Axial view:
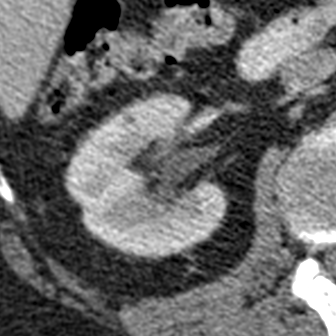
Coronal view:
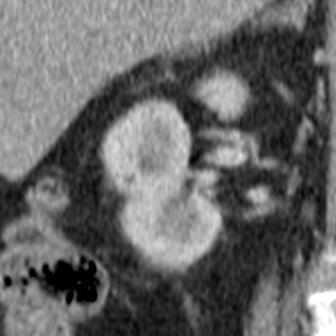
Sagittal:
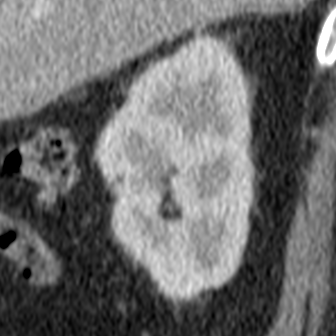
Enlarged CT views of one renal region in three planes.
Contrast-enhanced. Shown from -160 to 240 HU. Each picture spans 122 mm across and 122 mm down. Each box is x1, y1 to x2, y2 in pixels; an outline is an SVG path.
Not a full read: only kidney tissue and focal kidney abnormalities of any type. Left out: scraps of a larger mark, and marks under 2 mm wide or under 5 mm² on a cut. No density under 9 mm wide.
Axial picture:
Right kidney tissue: x1=65 y1=89 x2=227 y2=260, at the level of its middle third.
[{"finding": "lesion", "kidney": "right", "notes": "under 5 mm on this cut", "location": "x1=121 y1=111 x2=138 y2=126"}]
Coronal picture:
Right kidney tissue: in two parts, outline M153 100L164 101L174 107L179 113L187 129L188 154L186 177L184 182L185 191L189 194L199 191L203 194L209 195L219 207L220 211L219 238L205 256L201 257L194 265L181 272H172L150 263L140 255L133 246L125 234V230L122 225L125 198L120 191L114 188L109 178L104 160V146L110 131L135 108Z and outline M224 74L230 75L240 86L244 88V103L242 109L236 113L224 114L211 110L204 102L201 95V87L220 75Z.
[{"finding": "lesion", "kidney": "right", "notes": "smaller than 5 mm in this plane", "location": "x1=124 y1=172 x2=137 y2=184"},
{"finding": "lesion", "kidney": "right", "notes": "under 5 mm on this cut", "location": "x1=139 y1=159 x2=155 y2=171"}]
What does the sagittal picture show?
Right kidney x1=94 y1=31 x2=256 y2=301.
[{"finding": "lesion", "kidney": "right", "notes": "smaller than 5 mm in this plane", "location": "x1=112 y1=172 x2=126 y2=184"},
{"finding": "lesion", "kidney": "right", "notes": "only its edge is cut here", "location": "x1=228 y1=22 x2=248 y2=35"}]
The lesion at x1=121 y1=111 x2=138 y2=126 (axial), x1=124 y1=172 x2=137 y2=184 (coronal) and x1=112 y1=172 x2=126 y2=184 (sagittal) is one and the same: right kidney, anterior part, at the junction of the lower third and middle third, under 5 mm on the axial cut.